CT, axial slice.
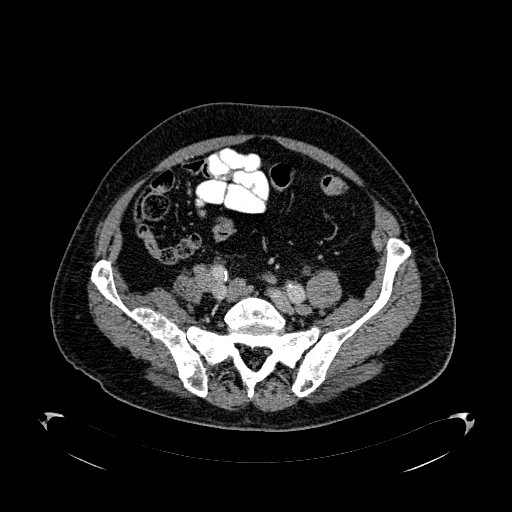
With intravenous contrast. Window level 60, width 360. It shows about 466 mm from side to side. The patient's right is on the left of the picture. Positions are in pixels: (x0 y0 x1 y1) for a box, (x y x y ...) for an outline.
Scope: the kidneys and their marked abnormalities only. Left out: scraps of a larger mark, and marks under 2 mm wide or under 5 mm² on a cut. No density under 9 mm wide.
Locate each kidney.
This slice is about 10 cm below the level of the kidneys and shows no kidney.
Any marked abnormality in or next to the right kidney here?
No.
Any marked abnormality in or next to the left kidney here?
No.